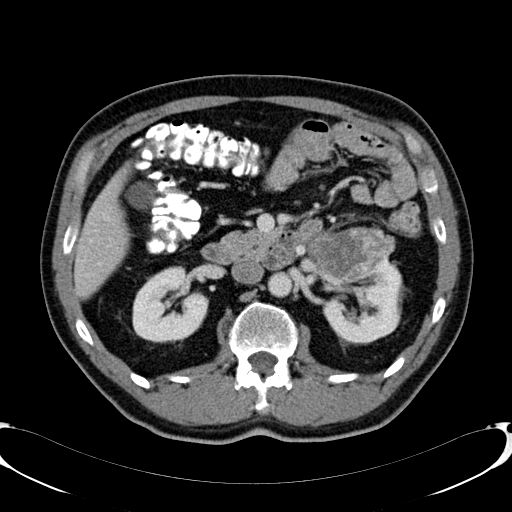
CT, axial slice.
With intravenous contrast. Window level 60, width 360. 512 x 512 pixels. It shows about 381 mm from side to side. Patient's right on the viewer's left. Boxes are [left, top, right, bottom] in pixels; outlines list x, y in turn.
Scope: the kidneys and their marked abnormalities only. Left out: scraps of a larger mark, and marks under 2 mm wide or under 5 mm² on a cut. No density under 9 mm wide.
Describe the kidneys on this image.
Right kidney tissue: outline [169, 268, 183, 268, 185, 270, 185, 279, 183, 286, 179, 290, 168, 294, 161, 301, 163, 304, 161, 316, 165, 318, 181, 315, 184, 311, 183, 299, 188, 295, 196, 292, 201, 293, 207, 299, 208, 308, 198, 329, 185, 339, 175, 341, 146, 340, 139, 336, 132, 327, 132, 310, 134, 302, 141, 288, 152, 277, 163, 270]. Left kidney tissue: outline [386, 260, 400, 274, 402, 280, 398, 295, 398, 323, 395, 331, 381, 339, 369, 343, 353, 343, 343, 339, 337, 335, 333, 330, 325, 316, 324, 308, 326, 303, 330, 299, 341, 299, 343, 301, 344, 306, 343, 313, 346, 317, 351, 320, 370, 316, 374, 311, 374, 308, 367, 300, 365, 292, 368, 285, 376, 280, 376, 277, 372, 276, 359, 281, 357, 279, 361, 278, 364, 275, 376, 272, 385, 263].
Focal abnormality of the left kidney, anterior part, 6.6 x 4.0 cm, outline [351, 228, 367, 228, 385, 232, 386, 234, 391, 235, 395, 238, 395, 249, 388, 257, 385, 264, 377, 272, 365, 275, 357, 280, 349, 281, 343, 278, 337, 279, 333, 276, 328, 276, 324, 274, 314, 266, 308, 257, 308, 243, 311, 239, 322, 231, 325, 230, 335, 233, 338, 231, 348, 230]; about 65 HU inside, darker than the nearby kidney tissue (about 140 HU).
No focal abnormality is recorded in the right kidney on this cut.